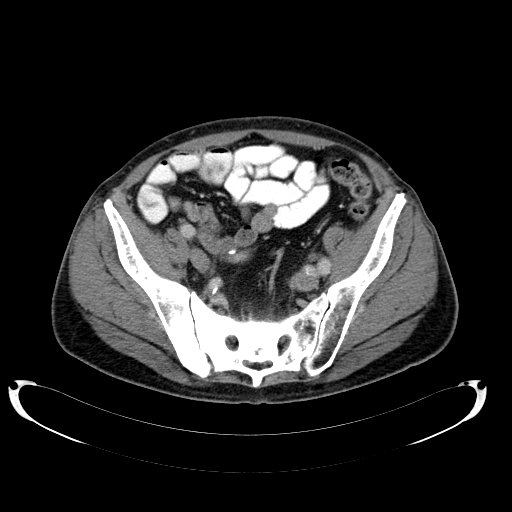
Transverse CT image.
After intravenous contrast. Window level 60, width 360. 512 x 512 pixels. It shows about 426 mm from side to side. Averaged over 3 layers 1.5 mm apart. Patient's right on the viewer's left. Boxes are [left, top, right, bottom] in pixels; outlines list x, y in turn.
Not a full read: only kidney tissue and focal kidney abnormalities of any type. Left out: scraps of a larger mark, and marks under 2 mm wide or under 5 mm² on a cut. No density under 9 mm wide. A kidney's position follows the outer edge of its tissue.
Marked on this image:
This slice is about 9 cm below the level of the kidneys and shows no kidney.